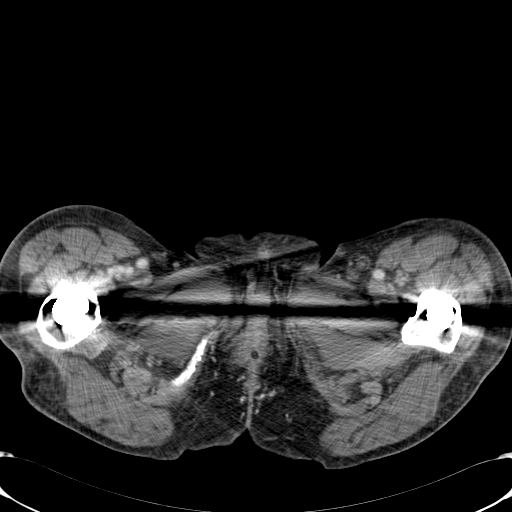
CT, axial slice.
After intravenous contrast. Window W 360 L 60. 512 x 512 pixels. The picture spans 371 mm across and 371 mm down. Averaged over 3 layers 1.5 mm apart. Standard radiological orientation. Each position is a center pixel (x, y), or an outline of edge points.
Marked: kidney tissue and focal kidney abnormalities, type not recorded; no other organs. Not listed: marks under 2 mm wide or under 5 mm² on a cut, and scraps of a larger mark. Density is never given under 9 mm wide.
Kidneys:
This slice is roughly 22 cm below the level of the kidneys and shows no kidney.